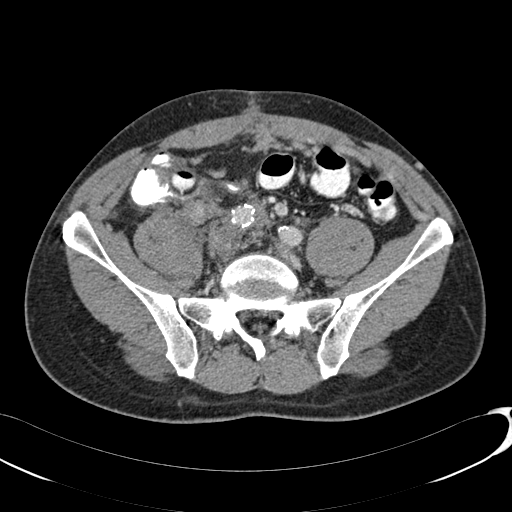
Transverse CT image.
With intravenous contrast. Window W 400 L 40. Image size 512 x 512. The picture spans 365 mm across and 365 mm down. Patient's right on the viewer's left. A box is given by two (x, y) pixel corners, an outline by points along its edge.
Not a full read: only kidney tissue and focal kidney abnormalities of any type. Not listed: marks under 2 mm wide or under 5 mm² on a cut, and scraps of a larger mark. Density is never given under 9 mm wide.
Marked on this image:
No kidney is on this slice, which lies about 8 cm below the level of the kidneys.